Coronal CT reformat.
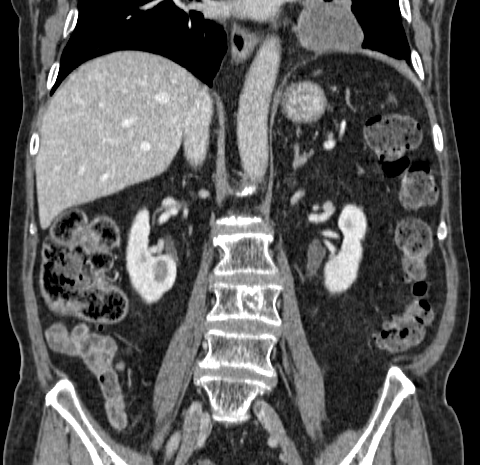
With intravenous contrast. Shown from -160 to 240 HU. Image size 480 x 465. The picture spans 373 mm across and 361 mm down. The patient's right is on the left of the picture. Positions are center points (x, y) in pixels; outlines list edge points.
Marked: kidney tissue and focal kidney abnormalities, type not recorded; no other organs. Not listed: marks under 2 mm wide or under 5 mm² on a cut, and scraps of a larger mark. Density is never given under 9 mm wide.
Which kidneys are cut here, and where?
Right kidney tissue: outline (142, 208) (147, 209) (149, 224) (149, 246) (152, 254) (155, 257) (172, 257) (174, 259) (176, 268) (176, 278) (174, 285) (169, 291) (154, 303) (145, 303) (141, 295) (134, 291) (131, 279) (128, 274) (128, 268) (126, 266) (126, 249) (128, 234) (131, 229) (133, 218). Left kidney tissue: outline (345, 205) (357, 205) (363, 211) (367, 222) (367, 230) (362, 240) (361, 262) (358, 268) (357, 278) (349, 289) (344, 291) (332, 291) (329, 289) (324, 280) (324, 268) (327, 262) (331, 260) (339, 252) (343, 244) (344, 235) (339, 228) (338, 222) (340, 214).
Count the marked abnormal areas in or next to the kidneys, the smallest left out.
None.
No abnormality is recorded in either kidney on this cut.